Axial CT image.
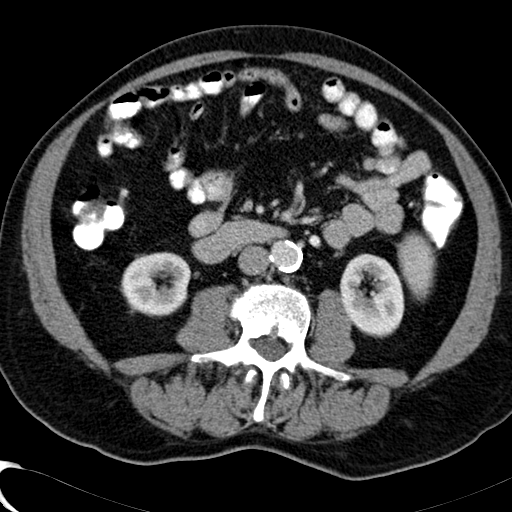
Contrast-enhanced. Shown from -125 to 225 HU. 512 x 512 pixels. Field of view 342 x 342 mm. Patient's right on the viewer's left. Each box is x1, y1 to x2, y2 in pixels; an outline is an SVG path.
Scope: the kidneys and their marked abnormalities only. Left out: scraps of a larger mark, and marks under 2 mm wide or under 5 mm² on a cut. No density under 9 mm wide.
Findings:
Right kidney tissue: x1=121 y1=251 x2=193 y2=318; the slice crosses its lower pole. Left kidney x1=338 y1=252 x2=406 y2=339.
No focal abnormality is marked in either kidney on this image.